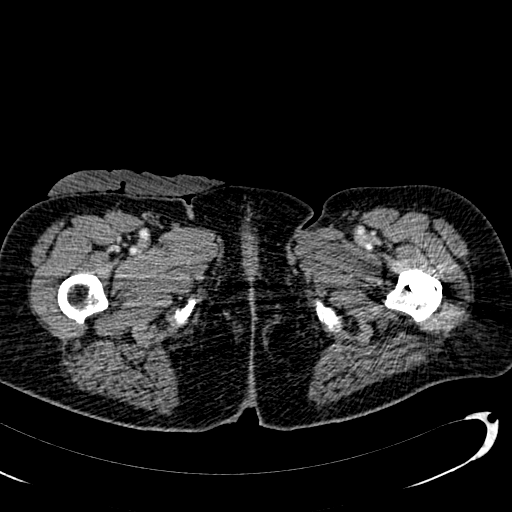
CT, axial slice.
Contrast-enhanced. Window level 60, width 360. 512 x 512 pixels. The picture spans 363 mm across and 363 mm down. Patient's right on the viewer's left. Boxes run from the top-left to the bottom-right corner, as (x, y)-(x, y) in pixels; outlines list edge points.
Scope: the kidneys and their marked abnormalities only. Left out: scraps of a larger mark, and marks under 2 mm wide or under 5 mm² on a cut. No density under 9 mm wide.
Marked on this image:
No kidney is on this slice, which lies roughly 20 cm below the level of the kidneys.